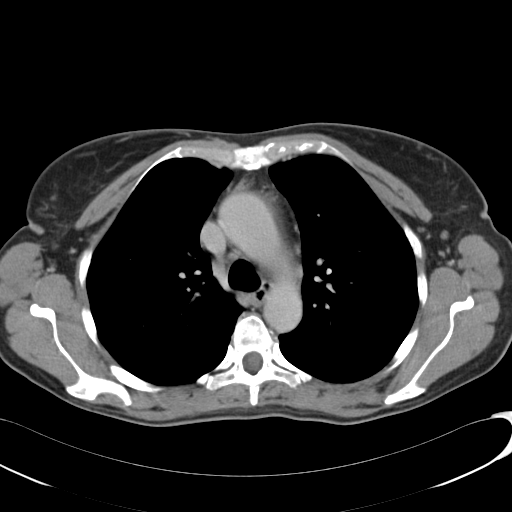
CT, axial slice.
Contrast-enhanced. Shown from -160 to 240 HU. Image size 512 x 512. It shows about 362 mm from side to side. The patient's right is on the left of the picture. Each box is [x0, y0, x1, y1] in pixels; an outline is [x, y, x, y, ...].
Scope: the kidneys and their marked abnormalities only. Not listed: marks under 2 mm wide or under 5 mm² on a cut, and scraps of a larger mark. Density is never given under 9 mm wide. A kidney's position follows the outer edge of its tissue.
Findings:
The slice lies above the level of the kidneys, by roughly 15 cm; no kidney tissue is cut.